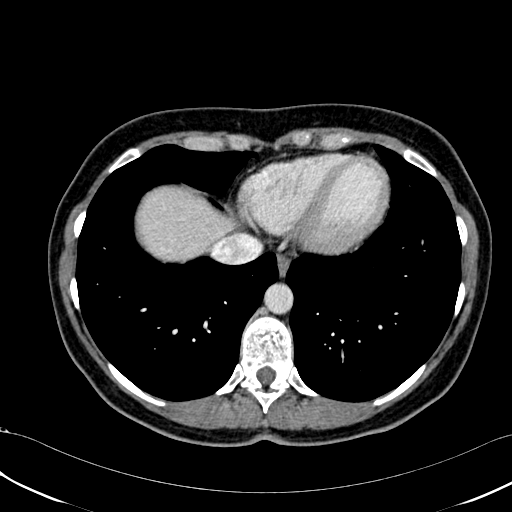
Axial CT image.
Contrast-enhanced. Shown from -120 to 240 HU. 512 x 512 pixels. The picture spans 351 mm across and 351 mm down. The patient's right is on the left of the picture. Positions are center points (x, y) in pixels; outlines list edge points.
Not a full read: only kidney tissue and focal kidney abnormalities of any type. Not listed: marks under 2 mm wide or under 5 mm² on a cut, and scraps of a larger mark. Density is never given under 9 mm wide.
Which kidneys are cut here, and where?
The slice lies above the level of the kidneys, by about 4 cm; no kidney tissue is cut.
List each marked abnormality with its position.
None.